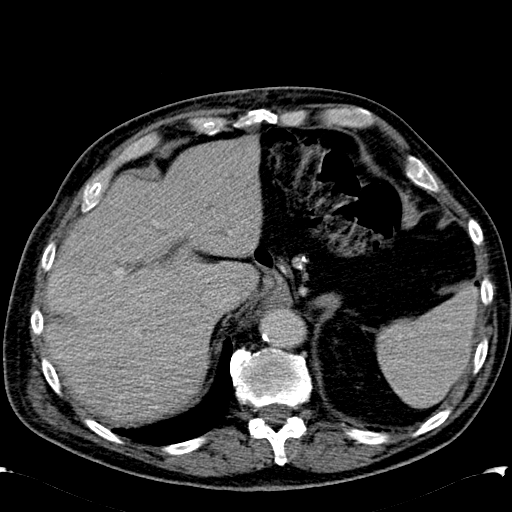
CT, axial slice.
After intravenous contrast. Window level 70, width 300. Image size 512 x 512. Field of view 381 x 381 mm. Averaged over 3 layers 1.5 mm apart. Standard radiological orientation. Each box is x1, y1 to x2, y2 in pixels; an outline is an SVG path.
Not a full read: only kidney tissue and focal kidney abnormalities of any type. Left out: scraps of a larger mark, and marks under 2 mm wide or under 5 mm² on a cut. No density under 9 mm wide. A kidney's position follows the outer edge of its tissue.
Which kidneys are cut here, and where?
No kidney is on this slice, which lies less than 3 cm above the level of the kidneys.
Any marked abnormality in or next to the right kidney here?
No.
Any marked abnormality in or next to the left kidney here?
No.